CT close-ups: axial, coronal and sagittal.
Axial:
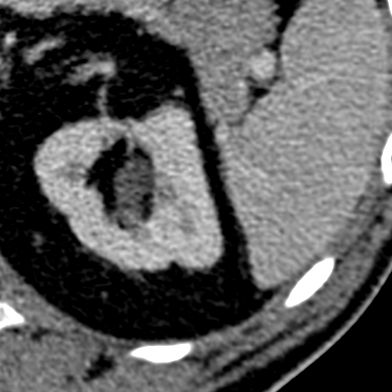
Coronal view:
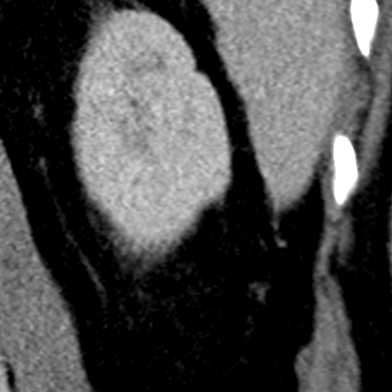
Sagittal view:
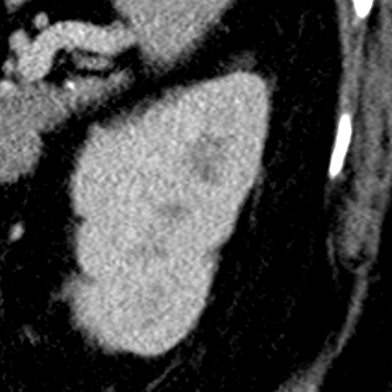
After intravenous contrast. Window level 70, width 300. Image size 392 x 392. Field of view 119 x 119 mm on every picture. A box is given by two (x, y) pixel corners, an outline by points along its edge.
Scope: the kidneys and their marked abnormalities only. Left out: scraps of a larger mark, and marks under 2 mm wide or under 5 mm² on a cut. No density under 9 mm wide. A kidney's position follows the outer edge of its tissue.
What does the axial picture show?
The left renal parenchyma is at (31, 100)-(224, 276).
No lesion is recorded in the left kidney on this cut.
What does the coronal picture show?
Left kidney (70, 4)-(233, 257).
No focal abnormality is marked in the left kidney on this image.
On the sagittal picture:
Left kidney tissue: (66, 64)-(271, 364).
No focal abnormality is marked in the left kidney on this image.